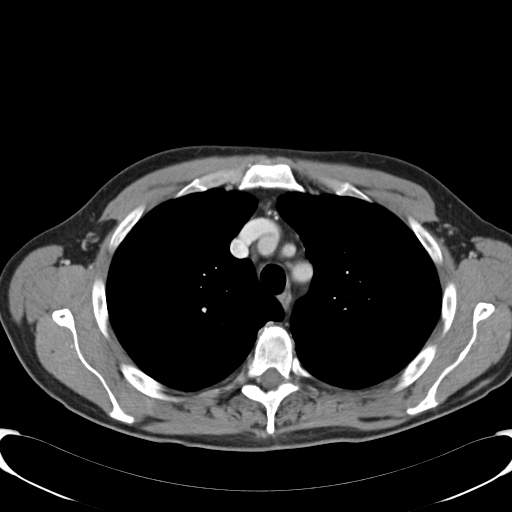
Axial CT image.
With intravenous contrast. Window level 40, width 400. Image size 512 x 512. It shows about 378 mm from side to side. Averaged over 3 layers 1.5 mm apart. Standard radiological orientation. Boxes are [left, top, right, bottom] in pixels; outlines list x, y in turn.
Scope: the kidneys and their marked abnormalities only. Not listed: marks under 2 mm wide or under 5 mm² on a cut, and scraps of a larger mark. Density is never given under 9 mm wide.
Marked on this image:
The slice lies above the level of the kidney, by roughly 22 cm; no kidney tissue is cut.